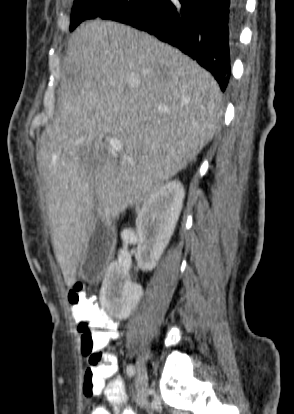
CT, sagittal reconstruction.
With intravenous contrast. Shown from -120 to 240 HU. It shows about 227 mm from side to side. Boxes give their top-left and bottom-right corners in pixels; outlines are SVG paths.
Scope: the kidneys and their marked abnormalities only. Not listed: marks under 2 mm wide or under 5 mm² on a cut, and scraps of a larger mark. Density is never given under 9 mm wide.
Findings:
Right kidney tissue: in two parts, outline M115 262L120 263L125 268V271L129 277L125 281L139 282L142 288V293L139 297L138 303L131 314L123 321L115 319L102 309L100 296L101 288L106 277L107 268Z and outline M174 179H179L181 183L183 191L182 208L180 209L177 215L174 229L168 242L167 248L160 254L156 264V268H151L149 272H145L138 264V250L135 248L138 238L137 233L139 232V227L137 223L138 216L140 212L144 209L147 202L160 189Z.